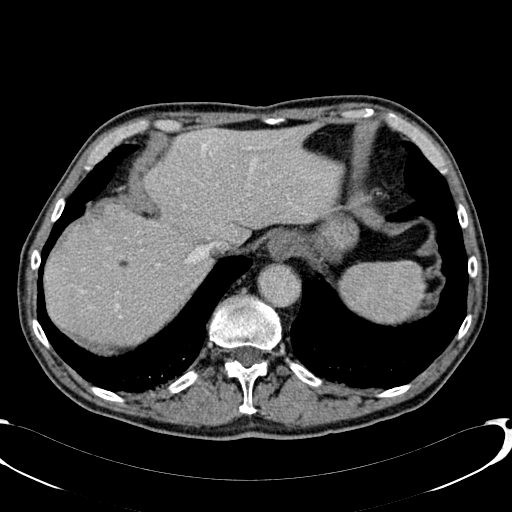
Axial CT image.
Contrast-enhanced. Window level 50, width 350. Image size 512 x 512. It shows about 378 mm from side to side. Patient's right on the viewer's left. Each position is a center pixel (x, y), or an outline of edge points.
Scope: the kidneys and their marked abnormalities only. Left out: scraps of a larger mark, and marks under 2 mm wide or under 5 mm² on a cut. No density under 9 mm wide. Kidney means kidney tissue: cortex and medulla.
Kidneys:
No kidney is on this slice, which lies about 4 cm above the level of the kidneys.